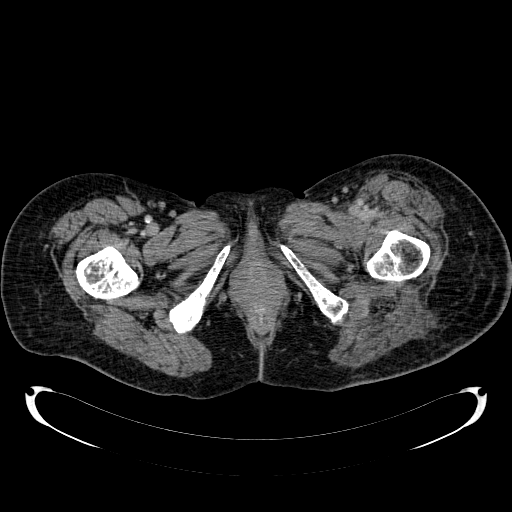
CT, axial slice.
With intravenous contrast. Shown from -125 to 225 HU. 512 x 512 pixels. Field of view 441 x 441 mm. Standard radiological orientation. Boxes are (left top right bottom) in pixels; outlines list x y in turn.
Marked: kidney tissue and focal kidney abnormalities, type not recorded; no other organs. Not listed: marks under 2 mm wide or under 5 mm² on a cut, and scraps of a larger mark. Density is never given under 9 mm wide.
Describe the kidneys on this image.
This slice is roughly 17 cm below the level of the kidneys and shows no kidney.